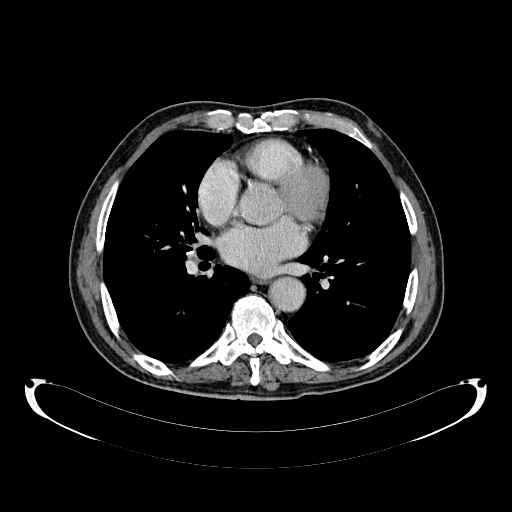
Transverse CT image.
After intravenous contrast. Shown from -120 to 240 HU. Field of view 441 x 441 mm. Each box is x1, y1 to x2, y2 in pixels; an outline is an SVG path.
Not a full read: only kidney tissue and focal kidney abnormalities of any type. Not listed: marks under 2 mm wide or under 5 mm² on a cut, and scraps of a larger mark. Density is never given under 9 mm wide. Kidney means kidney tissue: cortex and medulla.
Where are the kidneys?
No kidney is on this slice, which lies about 11 cm above the level of the kidneys.
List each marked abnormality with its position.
None.